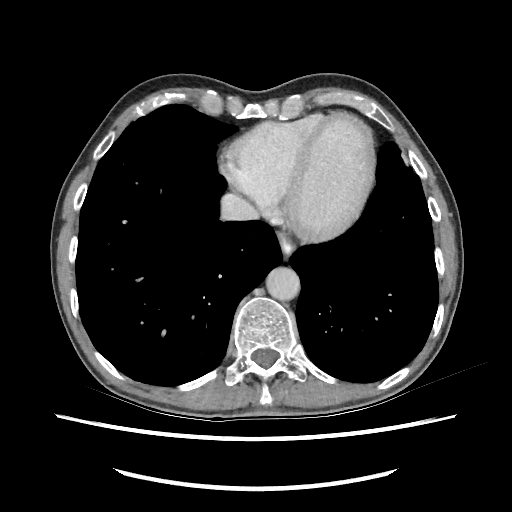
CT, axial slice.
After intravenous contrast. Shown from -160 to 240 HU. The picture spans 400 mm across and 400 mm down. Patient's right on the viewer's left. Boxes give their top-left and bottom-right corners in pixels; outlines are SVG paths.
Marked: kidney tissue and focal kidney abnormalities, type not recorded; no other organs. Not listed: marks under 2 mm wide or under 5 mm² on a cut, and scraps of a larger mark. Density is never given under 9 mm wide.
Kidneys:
No kidney is on this slice, which lies about 4 cm above the level of the kidneys.